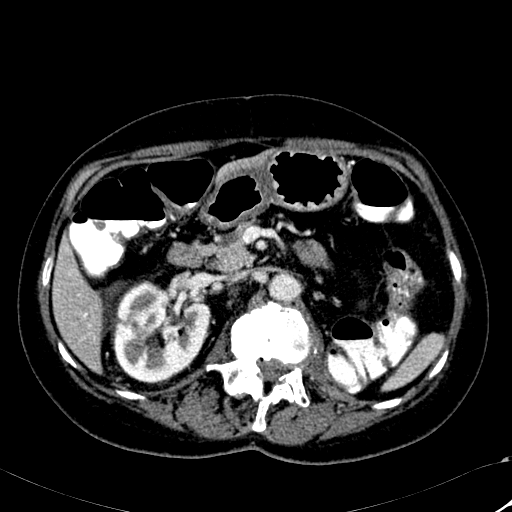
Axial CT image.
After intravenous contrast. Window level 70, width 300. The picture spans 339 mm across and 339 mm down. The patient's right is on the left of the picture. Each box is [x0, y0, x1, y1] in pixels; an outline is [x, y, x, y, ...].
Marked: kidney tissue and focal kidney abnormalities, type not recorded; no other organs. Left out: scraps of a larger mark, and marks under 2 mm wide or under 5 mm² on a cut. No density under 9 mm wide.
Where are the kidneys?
Right kidney tissue: outline [144, 283, 151, 283, 158, 288, 164, 290, 170, 297, 165, 309, 164, 327, 162, 331, 158, 332, 154, 336, 154, 341, 159, 347, 169, 344, 182, 336, 183, 331, 187, 325, 185, 311, 189, 306, 194, 304, 202, 305, 207, 307, 209, 311, 209, 324, 207, 333, 199, 352, 192, 362, 178, 373, 160, 381, 154, 382, 141, 382, 126, 372, 117, 358, 114, 345, 116, 332, 120, 325, 118, 319, 118, 307, 123, 298, 131, 290], at the level of its middle third. The left renal fossa holds no kidney.
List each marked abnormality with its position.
No abnormality is recorded in the right kidney on this cut.